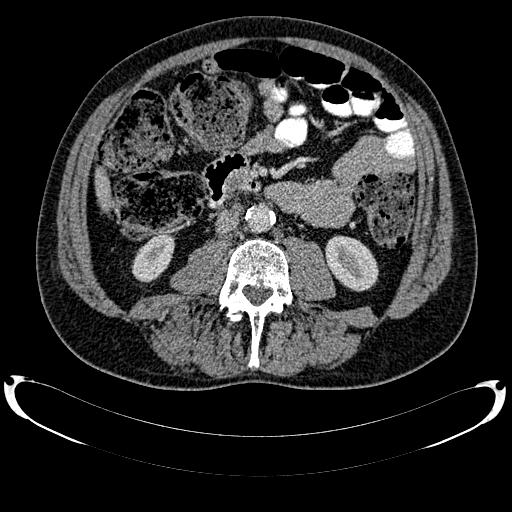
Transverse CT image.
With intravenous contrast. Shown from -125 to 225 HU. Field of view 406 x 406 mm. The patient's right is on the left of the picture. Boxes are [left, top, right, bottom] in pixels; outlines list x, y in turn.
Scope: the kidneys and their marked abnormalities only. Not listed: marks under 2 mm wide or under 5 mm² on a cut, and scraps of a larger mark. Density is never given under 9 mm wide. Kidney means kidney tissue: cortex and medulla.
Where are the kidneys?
Right kidney tissue: outline [158, 235, 167, 235, 173, 239, 173, 256, 167, 268, 158, 279, 148, 282, 141, 281, 137, 279, 134, 273, 134, 262, 136, 256, 139, 249, 144, 243], cut through its lower pole. Left kidney tissue: outline [336, 236, 352, 237, 364, 244, 372, 253, 378, 265, 378, 276, 369, 289, 363, 292, 354, 291, 341, 284, 330, 270, 327, 262, 327, 246, 329, 242], at the level of its lower pole.
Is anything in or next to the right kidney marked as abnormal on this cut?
No. No focal abnormality is recorded in the right kidney on this cut.
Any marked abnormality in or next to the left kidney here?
No. No focal abnormality is recorded in the left kidney on this cut.